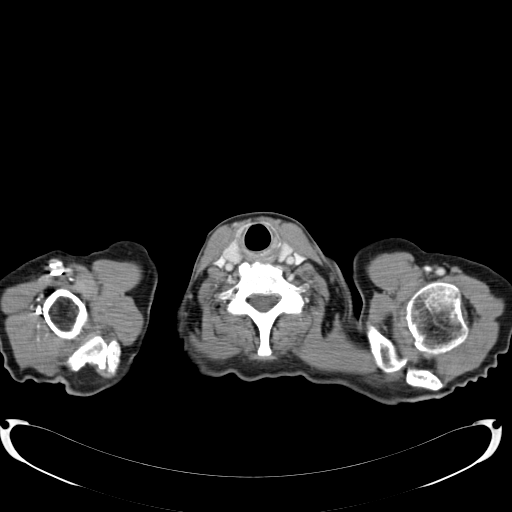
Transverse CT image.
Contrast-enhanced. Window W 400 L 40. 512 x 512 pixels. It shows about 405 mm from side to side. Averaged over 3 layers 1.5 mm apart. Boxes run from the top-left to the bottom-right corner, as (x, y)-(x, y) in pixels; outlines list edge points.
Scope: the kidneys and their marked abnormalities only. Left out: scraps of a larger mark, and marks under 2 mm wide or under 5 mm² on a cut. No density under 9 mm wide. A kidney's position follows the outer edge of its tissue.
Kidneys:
This slice is about 32 cm above the level of the kidney and shows no kidney.